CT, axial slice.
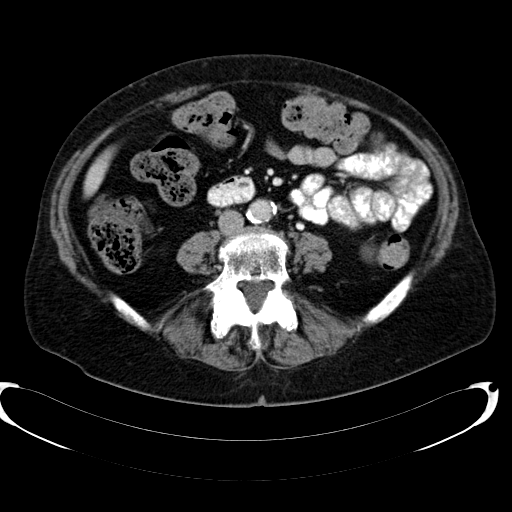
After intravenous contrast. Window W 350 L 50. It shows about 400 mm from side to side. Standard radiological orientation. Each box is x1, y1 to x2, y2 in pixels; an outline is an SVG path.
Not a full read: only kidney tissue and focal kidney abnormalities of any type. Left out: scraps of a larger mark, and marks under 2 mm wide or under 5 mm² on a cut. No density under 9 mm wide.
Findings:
This cut lies at the very end of the right kidney. On the left, this cut meets only the lesion; it joins the kidney tissue on other slices.
Lesion of the left kidney, at x1=359 y1=243 x2=378 y2=263; only its edge is cut here.